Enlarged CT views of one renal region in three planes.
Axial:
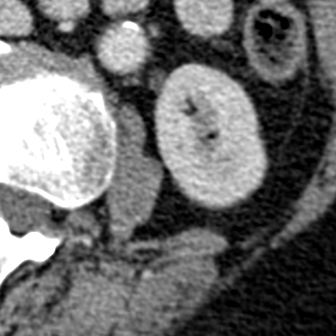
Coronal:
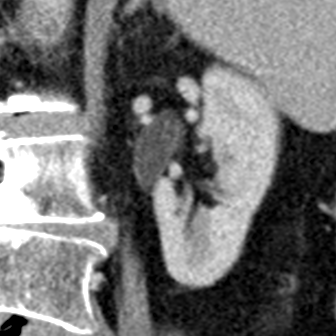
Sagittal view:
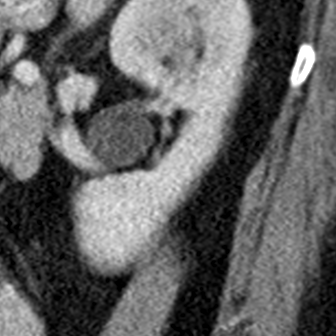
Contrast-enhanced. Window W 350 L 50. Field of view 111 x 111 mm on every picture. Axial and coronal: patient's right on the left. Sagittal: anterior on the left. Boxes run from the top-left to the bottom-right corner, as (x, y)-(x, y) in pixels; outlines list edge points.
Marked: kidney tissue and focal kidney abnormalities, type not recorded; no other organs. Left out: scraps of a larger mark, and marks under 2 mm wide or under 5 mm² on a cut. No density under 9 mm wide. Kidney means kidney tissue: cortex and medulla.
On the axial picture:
Left kidney tissue: (152, 60)-(270, 211); the slice crosses its lower pole.
No abnormality is recorded in the left kidney on this cut.
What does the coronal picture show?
Left kidney (150, 62)-(283, 292).
The left kidney shows no marked abnormality here.
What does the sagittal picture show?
Left kidney (75, 0)-(255, 275) (cut off by the picture's edge).
No focal abnormality is marked in the left kidney on this image.